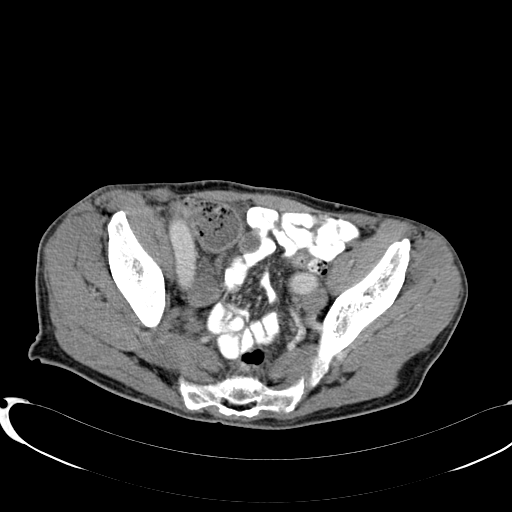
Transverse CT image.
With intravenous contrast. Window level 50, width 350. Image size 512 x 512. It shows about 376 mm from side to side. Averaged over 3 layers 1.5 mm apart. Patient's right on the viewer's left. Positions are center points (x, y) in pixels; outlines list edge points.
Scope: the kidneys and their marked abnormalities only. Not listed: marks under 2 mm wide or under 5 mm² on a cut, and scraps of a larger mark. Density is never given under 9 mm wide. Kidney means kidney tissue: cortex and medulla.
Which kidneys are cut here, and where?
The slice lies below the level of the kidneys, by about 13 cm; no kidney tissue is cut.
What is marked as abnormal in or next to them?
None.